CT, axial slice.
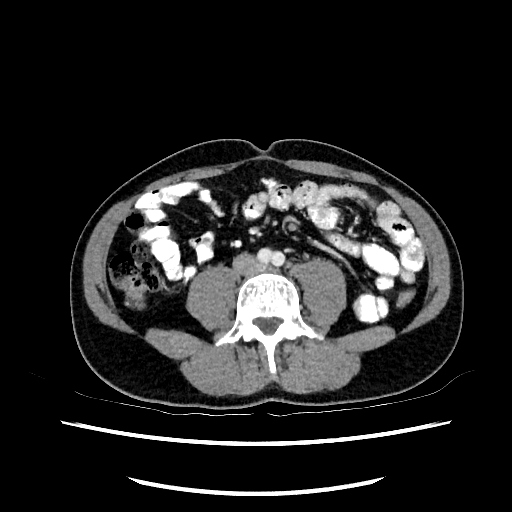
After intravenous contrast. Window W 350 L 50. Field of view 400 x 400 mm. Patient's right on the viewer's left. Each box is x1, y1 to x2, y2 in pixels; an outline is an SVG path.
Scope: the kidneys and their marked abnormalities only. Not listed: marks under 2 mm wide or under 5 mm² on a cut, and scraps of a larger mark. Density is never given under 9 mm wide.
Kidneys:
This slice is less than 3 cm below the level of the kidneys and shows no kidney.